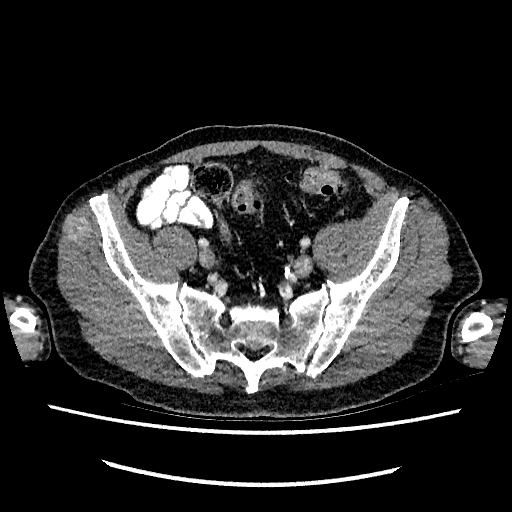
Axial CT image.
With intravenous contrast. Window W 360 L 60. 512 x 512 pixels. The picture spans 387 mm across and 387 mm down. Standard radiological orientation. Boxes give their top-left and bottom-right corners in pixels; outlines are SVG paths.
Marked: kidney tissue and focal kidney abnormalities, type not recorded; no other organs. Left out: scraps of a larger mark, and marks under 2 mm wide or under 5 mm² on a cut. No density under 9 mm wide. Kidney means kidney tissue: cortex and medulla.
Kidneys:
No kidney is on this slice, which lies about 11 cm below the level of the kidney.